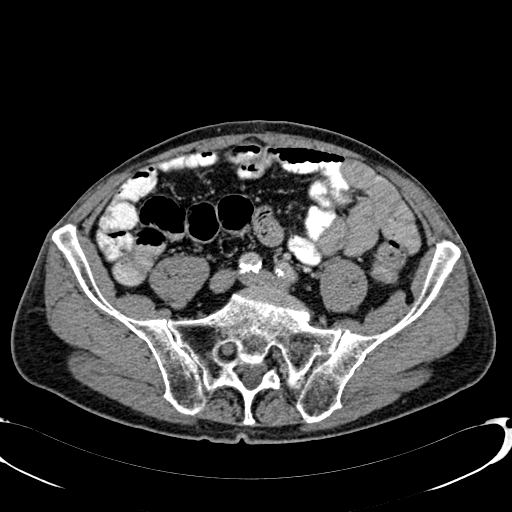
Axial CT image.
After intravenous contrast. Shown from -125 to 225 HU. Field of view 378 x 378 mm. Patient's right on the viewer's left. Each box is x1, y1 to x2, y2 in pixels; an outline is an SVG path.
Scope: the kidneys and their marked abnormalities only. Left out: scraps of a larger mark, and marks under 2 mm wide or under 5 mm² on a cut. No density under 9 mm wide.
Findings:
No kidney is on this slice, which lies about 4 cm below the level of the kidneys.